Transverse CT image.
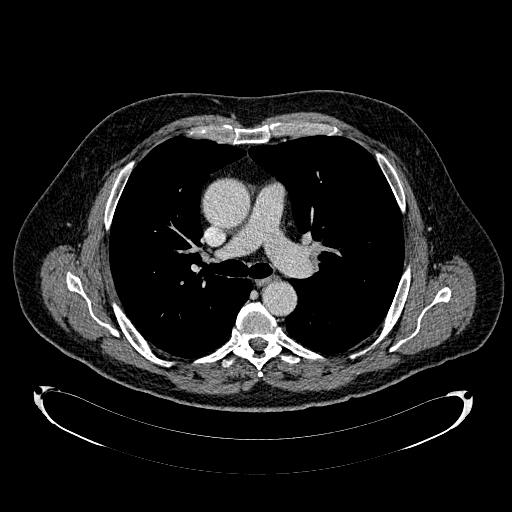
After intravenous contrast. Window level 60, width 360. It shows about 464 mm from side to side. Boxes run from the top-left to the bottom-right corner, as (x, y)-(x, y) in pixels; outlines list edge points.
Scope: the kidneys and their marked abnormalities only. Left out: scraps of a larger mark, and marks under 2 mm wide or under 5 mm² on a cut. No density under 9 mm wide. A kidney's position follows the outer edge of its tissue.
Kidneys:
No kidney is on this slice, which lies about 17 cm above the level of the kidneys.